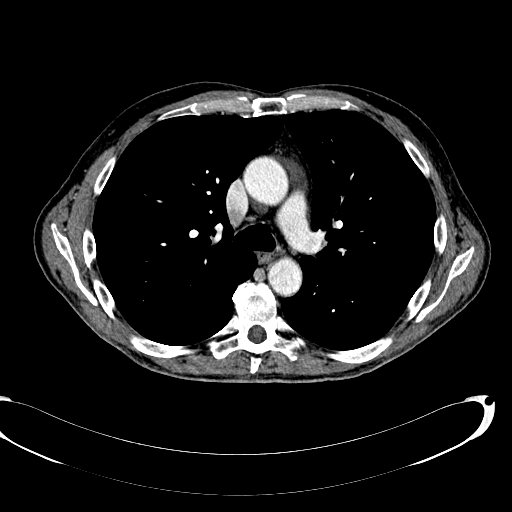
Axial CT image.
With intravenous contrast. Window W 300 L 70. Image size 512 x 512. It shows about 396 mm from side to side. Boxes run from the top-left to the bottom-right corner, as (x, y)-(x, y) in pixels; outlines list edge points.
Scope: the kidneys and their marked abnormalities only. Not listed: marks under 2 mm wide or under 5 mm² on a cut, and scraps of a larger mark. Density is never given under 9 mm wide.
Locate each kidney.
No kidney is on this slice, which lies about 15 cm above the level of the kidney.
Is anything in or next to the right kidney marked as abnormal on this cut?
No.
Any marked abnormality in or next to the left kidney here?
No.